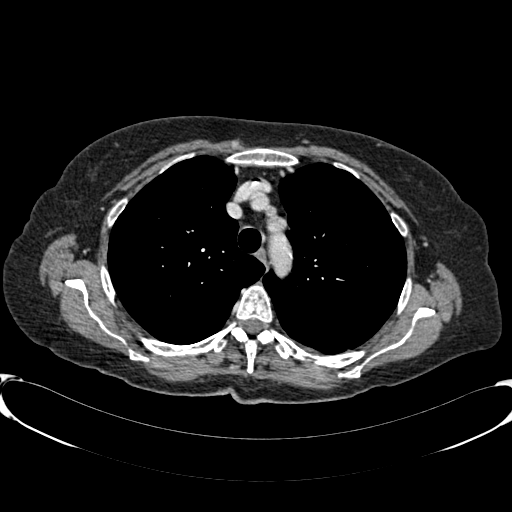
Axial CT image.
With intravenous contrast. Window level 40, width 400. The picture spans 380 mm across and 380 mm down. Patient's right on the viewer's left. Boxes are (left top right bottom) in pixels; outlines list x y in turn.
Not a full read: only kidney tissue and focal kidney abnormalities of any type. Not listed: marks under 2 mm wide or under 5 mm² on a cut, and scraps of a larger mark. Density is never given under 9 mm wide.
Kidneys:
No kidney is on this slice, which lies about 24 cm above the level of the kidney.